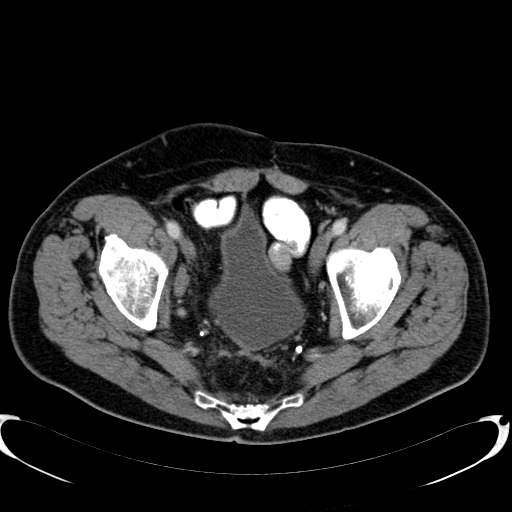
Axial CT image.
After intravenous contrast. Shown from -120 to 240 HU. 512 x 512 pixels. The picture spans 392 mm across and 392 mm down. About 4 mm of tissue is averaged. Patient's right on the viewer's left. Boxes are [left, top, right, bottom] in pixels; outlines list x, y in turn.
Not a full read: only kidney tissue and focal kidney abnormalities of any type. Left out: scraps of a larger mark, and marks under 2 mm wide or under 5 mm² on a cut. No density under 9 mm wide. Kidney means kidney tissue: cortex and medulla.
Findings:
No kidney is on this slice, which lies roughly 12 cm below the level of the kidneys.